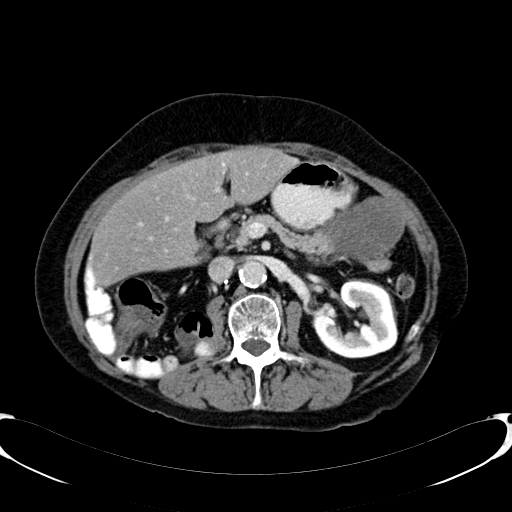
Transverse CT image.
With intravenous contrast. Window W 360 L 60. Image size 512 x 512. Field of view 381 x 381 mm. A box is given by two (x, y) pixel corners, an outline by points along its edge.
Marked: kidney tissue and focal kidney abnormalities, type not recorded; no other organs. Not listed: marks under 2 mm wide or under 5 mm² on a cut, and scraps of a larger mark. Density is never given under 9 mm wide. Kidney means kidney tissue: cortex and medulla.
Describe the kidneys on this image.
There is no right kidney. The left renal parenchyma is at (312, 279)-(400, 359), at the level of its mid portion.
The left kidney shows no marked lesion here.